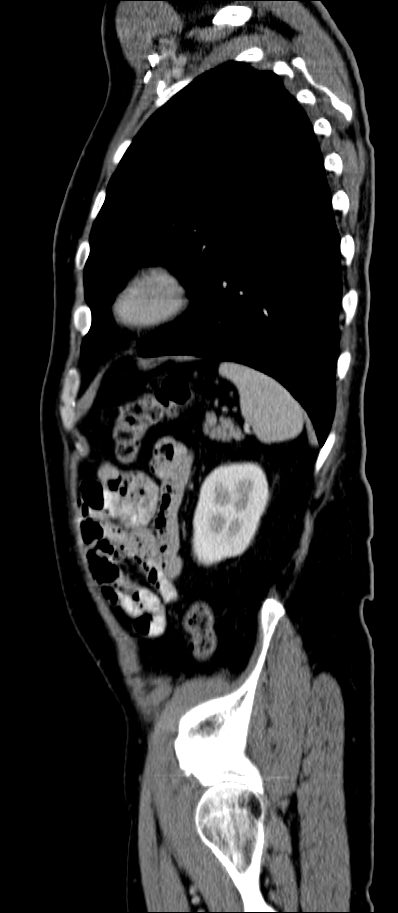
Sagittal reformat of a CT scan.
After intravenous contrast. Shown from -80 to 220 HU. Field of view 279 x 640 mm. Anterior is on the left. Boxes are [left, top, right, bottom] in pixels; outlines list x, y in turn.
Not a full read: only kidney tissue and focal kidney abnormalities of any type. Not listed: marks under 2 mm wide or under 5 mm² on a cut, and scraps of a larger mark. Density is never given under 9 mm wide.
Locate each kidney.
The left renal parenchyma is at [191, 460, 271, 567].
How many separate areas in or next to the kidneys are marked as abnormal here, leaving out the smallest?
None.
No focal abnormality is recorded in the left kidney on this cut.